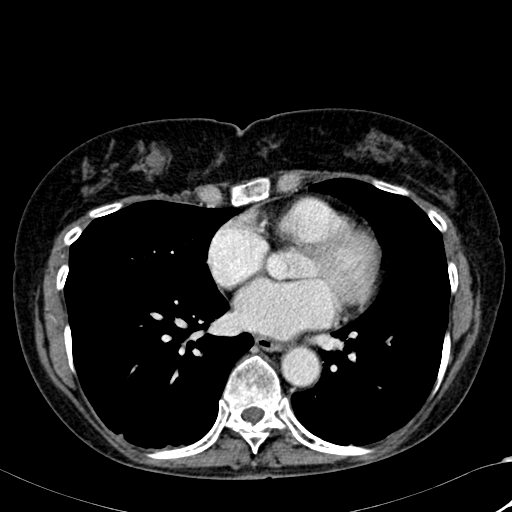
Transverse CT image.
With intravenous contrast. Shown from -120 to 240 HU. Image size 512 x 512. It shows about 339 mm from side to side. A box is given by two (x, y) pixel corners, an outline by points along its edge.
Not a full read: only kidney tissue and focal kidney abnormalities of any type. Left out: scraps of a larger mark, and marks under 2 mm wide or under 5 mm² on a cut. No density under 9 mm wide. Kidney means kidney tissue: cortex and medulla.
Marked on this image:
The slice lies above the level of the kidney, by about 10 cm; no kidney tissue is cut.